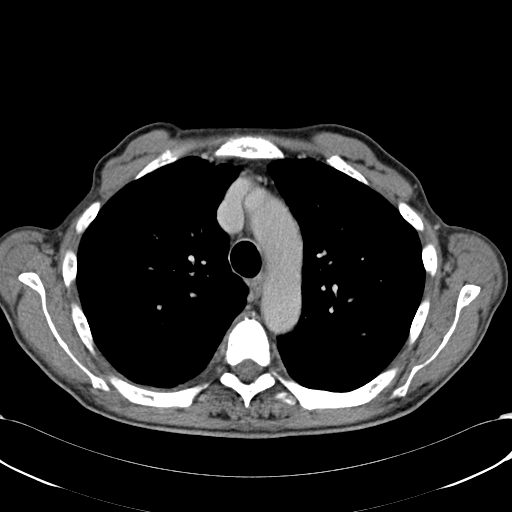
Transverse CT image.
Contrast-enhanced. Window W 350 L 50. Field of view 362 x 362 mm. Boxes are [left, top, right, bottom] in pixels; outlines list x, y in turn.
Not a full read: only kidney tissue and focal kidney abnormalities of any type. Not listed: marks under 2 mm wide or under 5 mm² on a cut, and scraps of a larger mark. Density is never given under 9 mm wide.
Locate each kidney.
The slice lies above the level of the kidneys, by roughly 21 cm; no kidney tissue is cut.
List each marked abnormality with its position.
None.